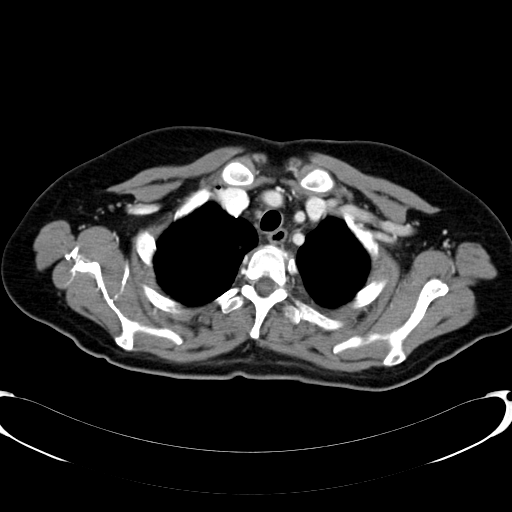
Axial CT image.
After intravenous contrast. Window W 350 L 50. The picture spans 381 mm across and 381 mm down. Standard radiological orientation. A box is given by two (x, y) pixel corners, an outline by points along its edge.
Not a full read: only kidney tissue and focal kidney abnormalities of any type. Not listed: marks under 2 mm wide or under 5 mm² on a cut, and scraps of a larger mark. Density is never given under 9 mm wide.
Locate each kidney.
This slice is about 18 cm above the level of the kidneys and shows no kidney.
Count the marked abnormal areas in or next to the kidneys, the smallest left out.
None.